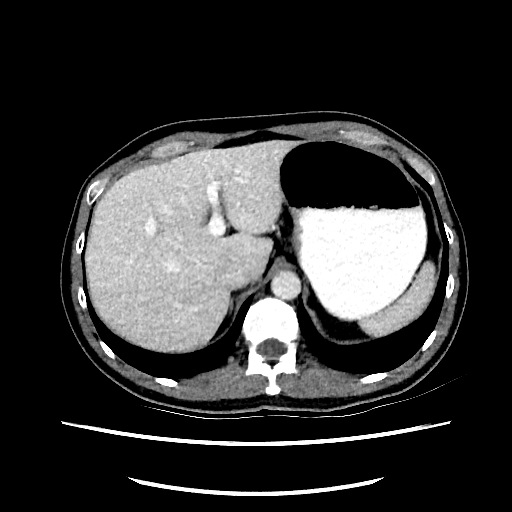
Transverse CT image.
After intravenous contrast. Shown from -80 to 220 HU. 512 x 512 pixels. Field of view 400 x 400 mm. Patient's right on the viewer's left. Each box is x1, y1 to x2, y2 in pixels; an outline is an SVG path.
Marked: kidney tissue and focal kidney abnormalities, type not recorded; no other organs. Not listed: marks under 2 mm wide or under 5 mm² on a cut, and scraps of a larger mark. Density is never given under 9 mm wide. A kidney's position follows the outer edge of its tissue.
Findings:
This slice is less than 3 cm above the level of the kidneys and shows no kidney.